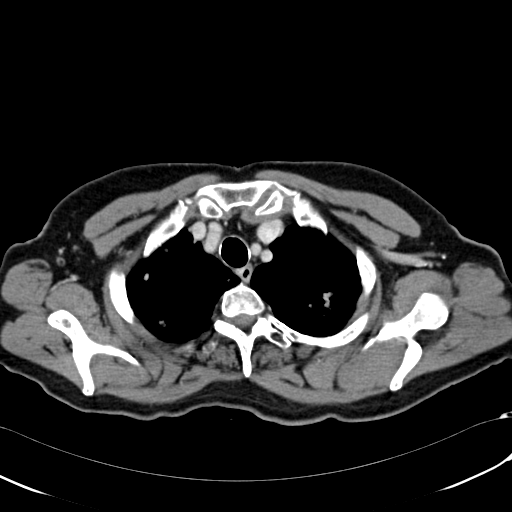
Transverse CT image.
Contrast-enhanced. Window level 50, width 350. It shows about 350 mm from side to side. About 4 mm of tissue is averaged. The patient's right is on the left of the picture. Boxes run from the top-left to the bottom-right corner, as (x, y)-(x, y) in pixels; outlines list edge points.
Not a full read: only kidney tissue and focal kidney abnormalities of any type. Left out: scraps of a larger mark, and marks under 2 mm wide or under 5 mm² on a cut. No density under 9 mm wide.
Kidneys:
No kidney is on this slice, which lies roughly 24 cm above the level of the kidneys.